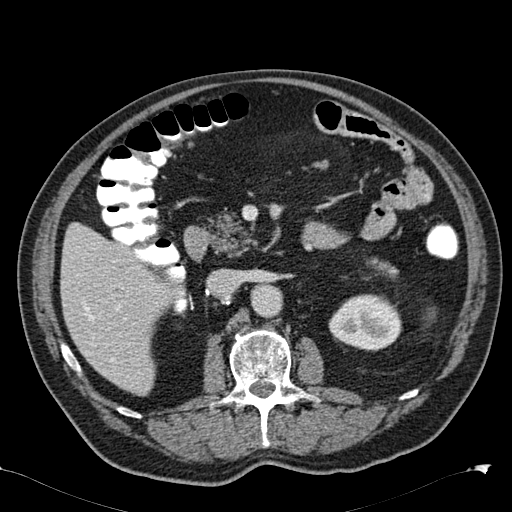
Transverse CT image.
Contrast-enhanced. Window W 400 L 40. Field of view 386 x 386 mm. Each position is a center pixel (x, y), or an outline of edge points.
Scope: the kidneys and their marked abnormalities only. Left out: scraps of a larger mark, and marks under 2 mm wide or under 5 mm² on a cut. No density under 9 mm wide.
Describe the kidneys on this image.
No right kidney on this image. Left kidney tissue: outline (358, 296) (381, 297) (383, 300) (389, 302) (397, 310) (399, 319) (401, 320) (401, 330) (399, 331) (397, 340) (393, 344) (387, 346) (386, 348) (378, 350) (367, 350) (345, 344) (344, 342) (338, 340) (334, 336) (329, 326) (334, 313) (346, 301); the slice crosses its upper pole.
No lesion is recorded in the left kidney on this cut.